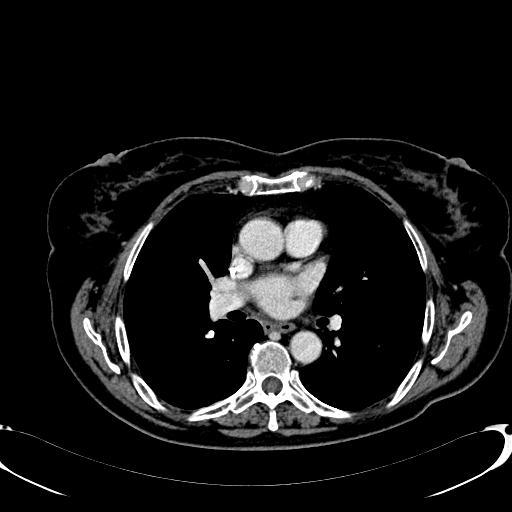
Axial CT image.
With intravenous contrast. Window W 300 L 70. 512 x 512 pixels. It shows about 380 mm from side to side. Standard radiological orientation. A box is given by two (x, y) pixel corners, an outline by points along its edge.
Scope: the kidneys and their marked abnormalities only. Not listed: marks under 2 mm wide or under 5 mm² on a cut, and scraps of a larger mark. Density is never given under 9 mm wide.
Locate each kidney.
The slice lies above the level of the kidneys, by about 13 cm; no kidney tissue is cut.
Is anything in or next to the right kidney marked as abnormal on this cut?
No.
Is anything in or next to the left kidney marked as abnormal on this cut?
No.